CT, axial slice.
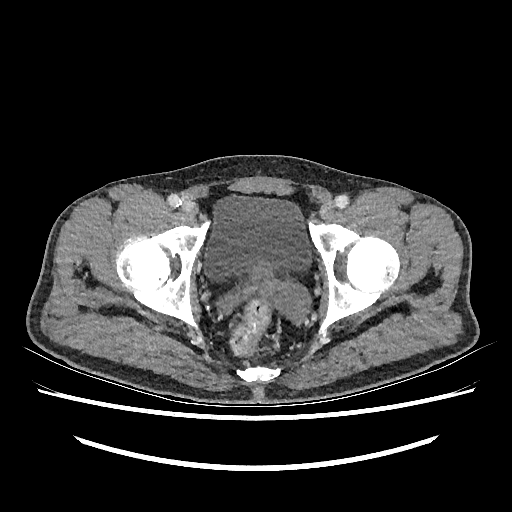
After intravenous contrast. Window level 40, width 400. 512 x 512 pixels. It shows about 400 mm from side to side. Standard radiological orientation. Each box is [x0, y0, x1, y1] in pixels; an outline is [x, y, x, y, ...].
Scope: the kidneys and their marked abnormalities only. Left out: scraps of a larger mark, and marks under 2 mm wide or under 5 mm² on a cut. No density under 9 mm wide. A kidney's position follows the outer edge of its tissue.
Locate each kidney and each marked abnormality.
The slice lies below the level of the kidneys, by about 16 cm; no kidney tissue is cut.